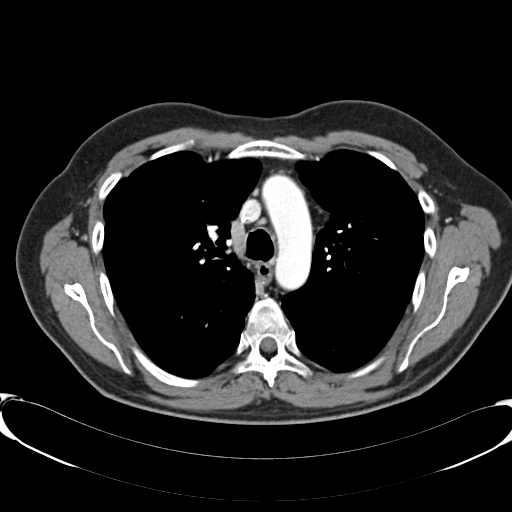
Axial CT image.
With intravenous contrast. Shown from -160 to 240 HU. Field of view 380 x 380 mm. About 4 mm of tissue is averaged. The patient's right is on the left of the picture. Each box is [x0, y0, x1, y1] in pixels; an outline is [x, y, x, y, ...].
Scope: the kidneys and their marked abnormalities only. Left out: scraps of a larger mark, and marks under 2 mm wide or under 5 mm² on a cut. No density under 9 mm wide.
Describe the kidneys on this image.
No kidney is on this slice, which lies about 22 cm above the level of the kidneys.